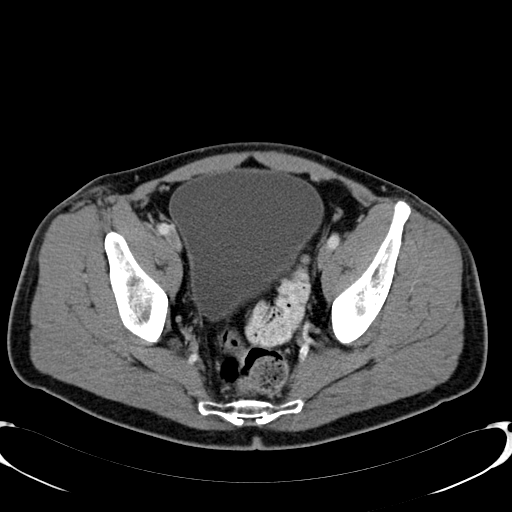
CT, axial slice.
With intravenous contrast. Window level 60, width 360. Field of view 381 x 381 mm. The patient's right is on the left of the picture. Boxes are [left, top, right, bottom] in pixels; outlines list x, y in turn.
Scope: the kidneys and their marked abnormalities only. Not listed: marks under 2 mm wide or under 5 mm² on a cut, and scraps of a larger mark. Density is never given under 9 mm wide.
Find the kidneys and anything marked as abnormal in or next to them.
No kidney is on this slice, which lies roughly 15 cm below the level of the kidneys.